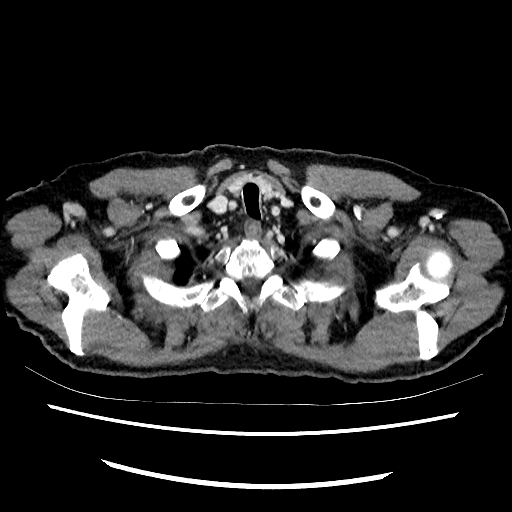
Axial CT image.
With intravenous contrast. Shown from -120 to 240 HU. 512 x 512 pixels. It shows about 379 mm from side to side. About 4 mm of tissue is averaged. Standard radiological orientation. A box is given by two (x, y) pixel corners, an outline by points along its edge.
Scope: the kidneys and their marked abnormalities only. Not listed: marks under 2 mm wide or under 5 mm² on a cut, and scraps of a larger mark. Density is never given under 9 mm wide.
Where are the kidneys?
No kidney is on this slice, which lies about 28 cm above the level of the kidneys.
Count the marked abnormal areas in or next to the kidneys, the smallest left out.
None.